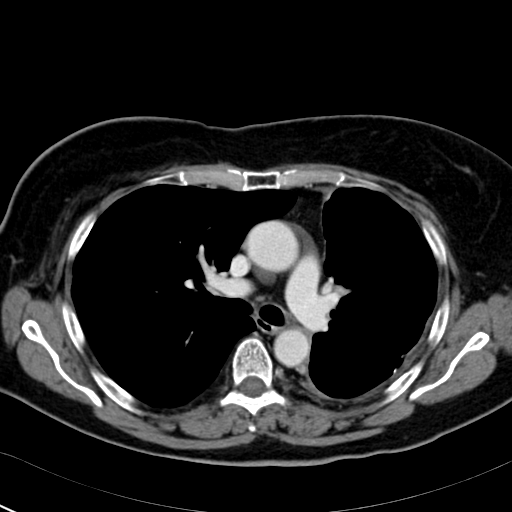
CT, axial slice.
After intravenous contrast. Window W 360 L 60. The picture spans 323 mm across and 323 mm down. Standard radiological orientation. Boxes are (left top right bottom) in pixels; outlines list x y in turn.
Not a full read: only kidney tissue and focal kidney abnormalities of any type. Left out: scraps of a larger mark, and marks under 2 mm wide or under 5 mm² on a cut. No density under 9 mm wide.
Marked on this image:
The slice lies above the level of the kidneys, by about 16 cm; no kidney tissue is cut.